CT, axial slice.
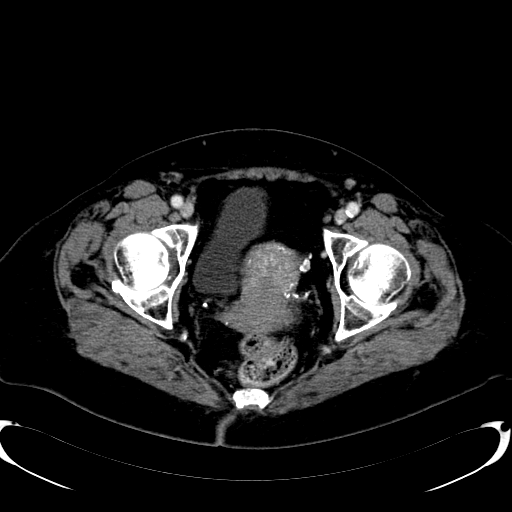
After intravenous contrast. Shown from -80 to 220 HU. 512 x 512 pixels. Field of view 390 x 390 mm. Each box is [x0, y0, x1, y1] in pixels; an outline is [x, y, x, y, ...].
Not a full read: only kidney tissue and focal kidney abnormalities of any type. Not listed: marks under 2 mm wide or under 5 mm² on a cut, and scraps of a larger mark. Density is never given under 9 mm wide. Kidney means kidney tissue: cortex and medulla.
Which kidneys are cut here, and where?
This slice is about 15 cm below the level of the kidney and shows no kidney.
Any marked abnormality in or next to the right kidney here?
No.
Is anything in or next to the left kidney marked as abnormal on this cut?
No.